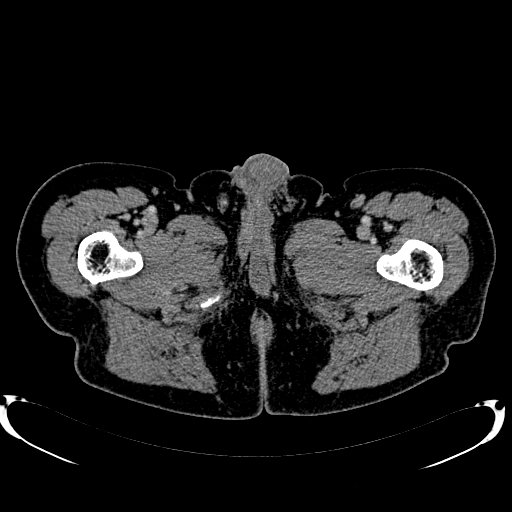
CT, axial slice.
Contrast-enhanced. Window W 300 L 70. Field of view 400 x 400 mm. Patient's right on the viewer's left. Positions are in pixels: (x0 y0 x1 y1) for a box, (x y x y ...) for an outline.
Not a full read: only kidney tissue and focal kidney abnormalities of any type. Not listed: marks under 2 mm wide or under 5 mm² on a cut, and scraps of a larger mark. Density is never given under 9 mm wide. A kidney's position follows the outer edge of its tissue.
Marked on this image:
The slice lies below the level of the kidneys, by roughly 24 cm; no kidney tissue is cut.